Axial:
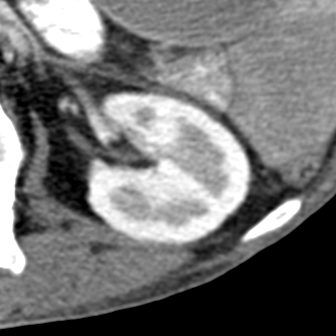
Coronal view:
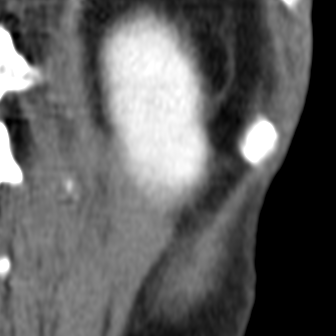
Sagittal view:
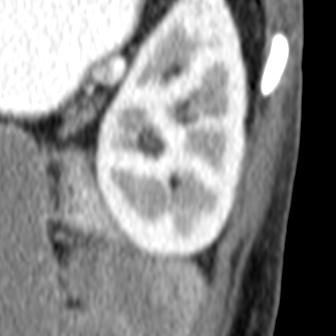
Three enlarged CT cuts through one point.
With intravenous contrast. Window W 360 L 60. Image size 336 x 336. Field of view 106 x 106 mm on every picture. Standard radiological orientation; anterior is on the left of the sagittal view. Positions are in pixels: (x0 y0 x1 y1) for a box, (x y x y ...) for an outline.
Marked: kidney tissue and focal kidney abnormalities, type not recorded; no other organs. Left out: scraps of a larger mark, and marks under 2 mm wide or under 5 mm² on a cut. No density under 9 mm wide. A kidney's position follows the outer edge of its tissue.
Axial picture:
Left kidney tissue: outline (116 94 153 94 155 96 178 100 184 104 191 105 194 110 203 113 211 121 217 123 236 140 236 144 240 146 240 151 242 153 244 152 246 156 249 167 249 186 244 199 226 217 207 232 199 234 193 240 184 242 158 242 148 238 138 238 118 228 114 228 106 220 101 218 90 206 90 196 88 194 88 181 92 175 93 162 106 162 122 172 140 174 154 168 156 163 168 153 168 149 160 139 142 135 130 127 126 127 120 123 113 123 109 119 109 115 105 110 107 106 105 99 107 96 114 96).
The left kidney shows no marked lesion here.
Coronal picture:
Left kidney tissue: outline (129 28 158 28 167 33 185 54 186 59 193 69 197 86 203 96 203 135 206 146 198 160 197 182 192 189 183 195 160 195 137 183 136 164 123 145 119 136 118 127 109 117 109 65 104 53 112 44 114 36).
The left kidney shows no marked lesion here.
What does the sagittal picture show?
Left kidney tissue: outline (183 0 222 0 231 15 246 72 244 156 240 165 236 193 230 207 229 215 220 231 205 250 193 256 162 256 143 251 114 221 99 185 97 158 101 129 122 81 137 54 158 30 166 17).
No lesion is recorded in the left kidney on this cut.